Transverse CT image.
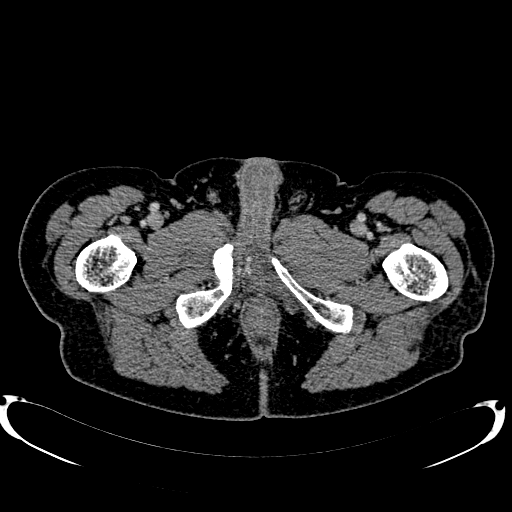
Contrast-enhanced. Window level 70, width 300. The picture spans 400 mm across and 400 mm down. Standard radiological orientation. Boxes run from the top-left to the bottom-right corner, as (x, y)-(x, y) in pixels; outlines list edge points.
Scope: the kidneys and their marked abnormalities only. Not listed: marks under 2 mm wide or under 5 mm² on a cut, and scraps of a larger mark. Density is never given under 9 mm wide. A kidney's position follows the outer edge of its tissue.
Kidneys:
This slice is about 22 cm below the level of the kidneys and shows no kidney.